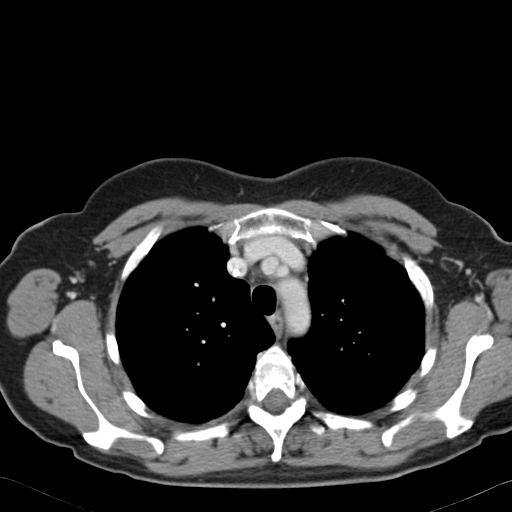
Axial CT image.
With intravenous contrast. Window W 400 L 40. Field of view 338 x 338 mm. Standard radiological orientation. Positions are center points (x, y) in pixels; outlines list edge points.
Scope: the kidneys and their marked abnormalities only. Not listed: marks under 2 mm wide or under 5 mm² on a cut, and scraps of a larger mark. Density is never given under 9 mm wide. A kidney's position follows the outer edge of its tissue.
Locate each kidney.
The slice lies above the level of the kidneys, by about 18 cm; no kidney tissue is cut.
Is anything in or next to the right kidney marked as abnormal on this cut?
No.
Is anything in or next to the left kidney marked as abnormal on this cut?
No.